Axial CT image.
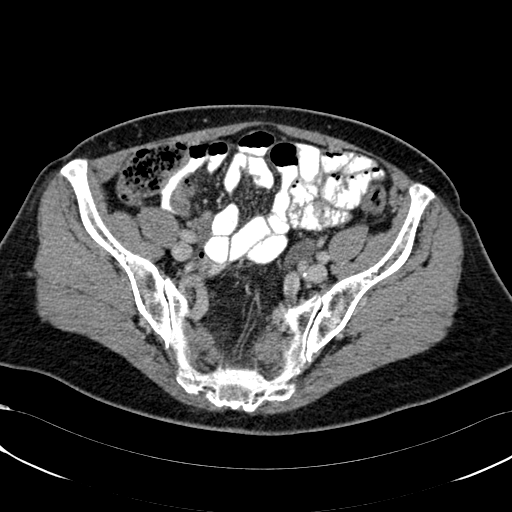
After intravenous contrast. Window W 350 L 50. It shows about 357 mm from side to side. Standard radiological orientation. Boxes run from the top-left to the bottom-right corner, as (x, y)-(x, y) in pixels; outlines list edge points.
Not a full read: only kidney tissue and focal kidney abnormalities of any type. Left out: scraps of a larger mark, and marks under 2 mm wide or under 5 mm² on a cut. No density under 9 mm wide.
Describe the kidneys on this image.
This slice is roughly 6 cm below the level of the kidneys and shows no kidney.